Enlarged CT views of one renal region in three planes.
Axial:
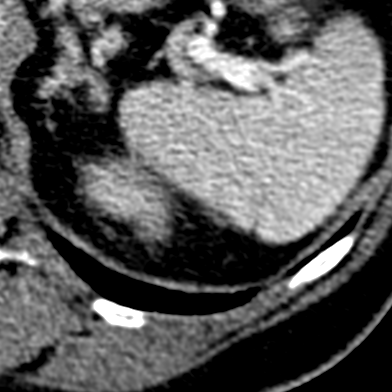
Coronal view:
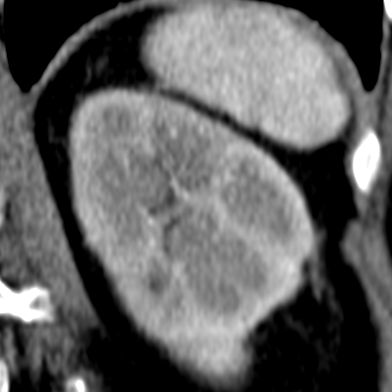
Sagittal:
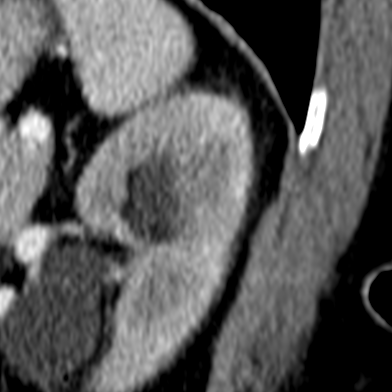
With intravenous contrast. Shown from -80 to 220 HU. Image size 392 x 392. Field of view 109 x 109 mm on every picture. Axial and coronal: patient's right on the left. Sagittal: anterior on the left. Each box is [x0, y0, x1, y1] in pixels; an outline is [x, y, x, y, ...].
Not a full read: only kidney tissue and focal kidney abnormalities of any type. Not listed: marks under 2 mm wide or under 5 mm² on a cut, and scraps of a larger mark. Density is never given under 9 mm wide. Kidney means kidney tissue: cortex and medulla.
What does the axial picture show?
The left renal parenchyma is at [76, 158, 171, 246], at the level of its upper pole.
The left kidney shows no marked lesion here.
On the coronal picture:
The left renal parenchyma is at [66, 85, 317, 384].
The left kidney shows no marked lesion here.
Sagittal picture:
Left kidney tissue: [72, 85, 257, 391].
The left kidney shows no marked lesion here.